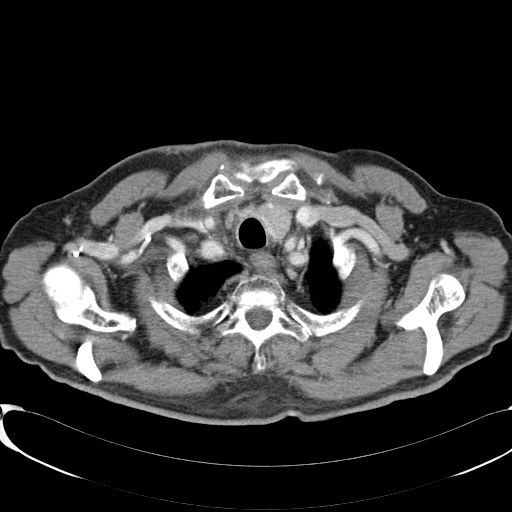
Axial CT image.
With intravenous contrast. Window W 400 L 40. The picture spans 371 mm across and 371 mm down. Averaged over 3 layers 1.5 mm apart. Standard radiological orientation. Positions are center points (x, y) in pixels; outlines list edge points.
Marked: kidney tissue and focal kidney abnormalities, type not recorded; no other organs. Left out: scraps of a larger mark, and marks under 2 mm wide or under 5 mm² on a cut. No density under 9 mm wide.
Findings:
No kidney is on this slice, which lies about 23 cm above the level of the kidneys.